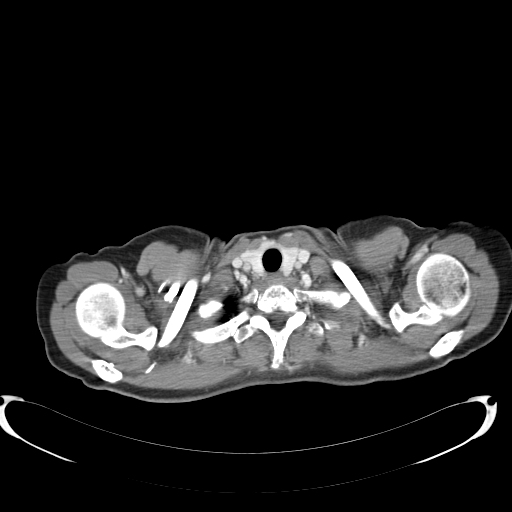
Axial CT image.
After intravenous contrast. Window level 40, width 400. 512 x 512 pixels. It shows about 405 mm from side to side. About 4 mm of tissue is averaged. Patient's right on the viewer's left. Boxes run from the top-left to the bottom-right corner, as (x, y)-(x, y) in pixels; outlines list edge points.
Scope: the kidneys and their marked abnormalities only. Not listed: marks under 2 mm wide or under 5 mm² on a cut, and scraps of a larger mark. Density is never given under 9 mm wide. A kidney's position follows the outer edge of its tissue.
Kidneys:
No kidney is on this slice, which lies about 26 cm above the level of the kidney.